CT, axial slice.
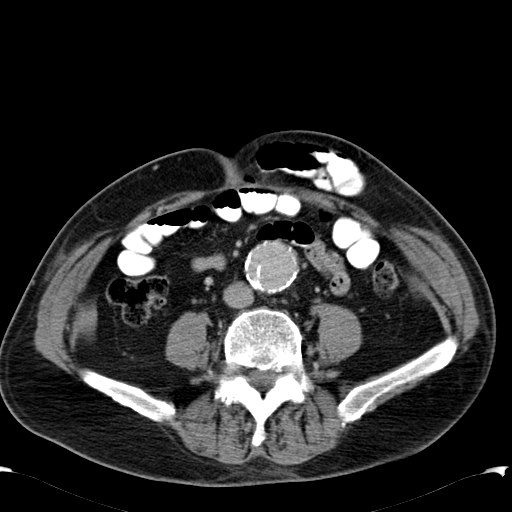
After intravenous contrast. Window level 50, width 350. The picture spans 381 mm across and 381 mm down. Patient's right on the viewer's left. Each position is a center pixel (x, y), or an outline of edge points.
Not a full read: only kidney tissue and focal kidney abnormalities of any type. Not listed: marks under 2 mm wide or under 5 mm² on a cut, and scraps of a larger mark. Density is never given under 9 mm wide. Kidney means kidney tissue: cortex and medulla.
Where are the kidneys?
This slice is roughly 3 cm below the level of the kidneys and shows no kidney.
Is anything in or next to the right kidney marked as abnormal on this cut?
No.
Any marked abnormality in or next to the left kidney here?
No.